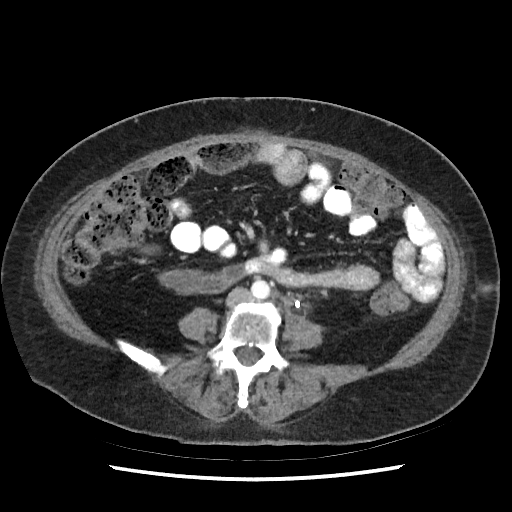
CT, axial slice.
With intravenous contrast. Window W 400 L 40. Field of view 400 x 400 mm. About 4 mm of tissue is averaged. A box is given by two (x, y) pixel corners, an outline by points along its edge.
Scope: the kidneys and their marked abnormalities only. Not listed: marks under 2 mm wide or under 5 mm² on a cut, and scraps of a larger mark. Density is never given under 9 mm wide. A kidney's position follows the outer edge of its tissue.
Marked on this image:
The slice lies below the level of the kidneys, by less than 3 cm; no kidney tissue is cut.